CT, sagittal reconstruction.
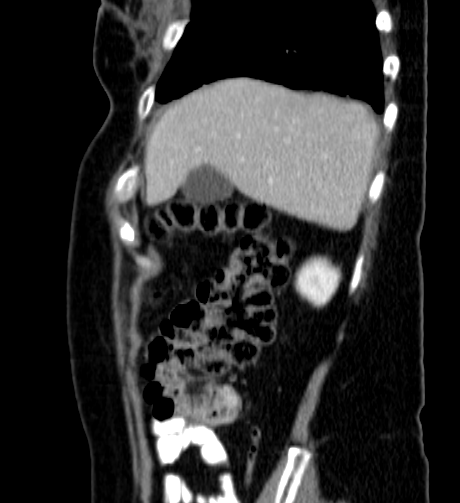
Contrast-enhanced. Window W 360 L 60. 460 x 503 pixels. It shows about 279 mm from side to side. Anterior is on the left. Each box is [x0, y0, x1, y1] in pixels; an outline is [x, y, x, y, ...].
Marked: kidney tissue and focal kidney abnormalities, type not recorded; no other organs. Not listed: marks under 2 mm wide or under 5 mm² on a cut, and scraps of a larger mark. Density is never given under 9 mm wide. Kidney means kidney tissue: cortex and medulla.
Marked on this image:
Right kidney tissue: [295, 258, 342, 308].
No focal abnormality is marked in the right kidney on this image.